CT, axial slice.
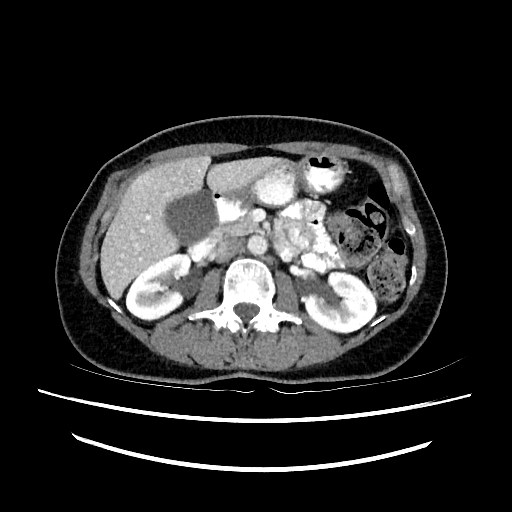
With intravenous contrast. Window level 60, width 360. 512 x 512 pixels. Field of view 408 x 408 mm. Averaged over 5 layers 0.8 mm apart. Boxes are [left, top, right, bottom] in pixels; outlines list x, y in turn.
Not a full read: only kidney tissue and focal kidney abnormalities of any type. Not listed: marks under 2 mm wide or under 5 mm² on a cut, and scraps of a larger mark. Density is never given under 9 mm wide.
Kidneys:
Right kidney tissue: [124, 252, 193, 322], at the level of its mid portion. The left renal parenchyma is at [304, 271, 379, 335].
No lesion is recorded in either kidney on this cut.